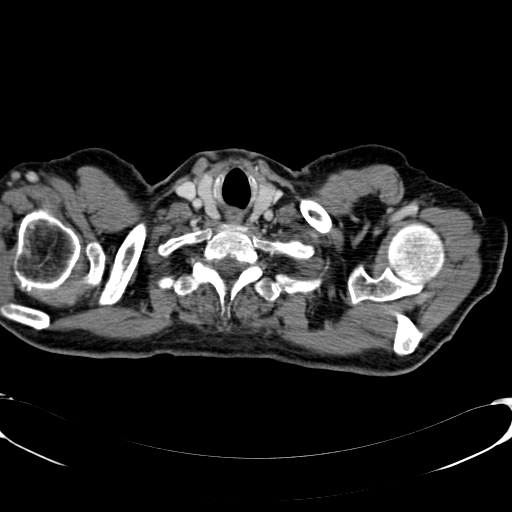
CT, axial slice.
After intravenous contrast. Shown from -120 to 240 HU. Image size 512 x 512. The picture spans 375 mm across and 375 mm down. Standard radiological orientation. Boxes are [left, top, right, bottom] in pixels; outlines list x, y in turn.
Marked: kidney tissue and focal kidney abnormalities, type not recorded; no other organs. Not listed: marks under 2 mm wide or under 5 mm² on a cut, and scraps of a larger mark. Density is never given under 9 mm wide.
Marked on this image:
The slice lies above the level of the kidneys, by roughly 27 cm; no kidney tissue is cut.